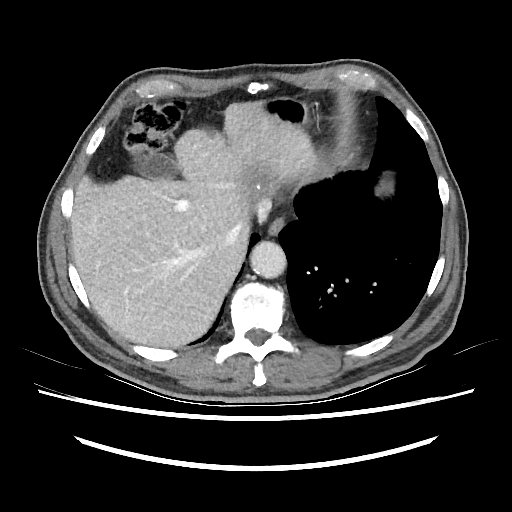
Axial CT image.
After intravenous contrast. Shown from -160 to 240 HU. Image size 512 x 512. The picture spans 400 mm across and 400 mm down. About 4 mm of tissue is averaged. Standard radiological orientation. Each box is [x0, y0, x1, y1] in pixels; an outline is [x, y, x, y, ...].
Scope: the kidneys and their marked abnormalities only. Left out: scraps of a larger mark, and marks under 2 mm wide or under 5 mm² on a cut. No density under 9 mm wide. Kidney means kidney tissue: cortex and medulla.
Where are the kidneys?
The slice lies above the level of the kidneys, by about 3 cm; no kidney tissue is cut.
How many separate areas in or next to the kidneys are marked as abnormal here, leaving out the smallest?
None.